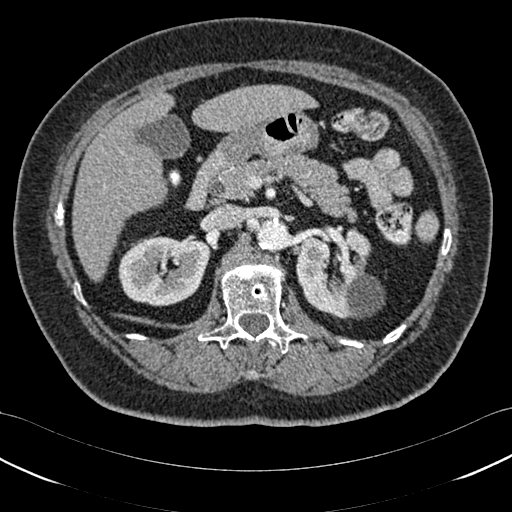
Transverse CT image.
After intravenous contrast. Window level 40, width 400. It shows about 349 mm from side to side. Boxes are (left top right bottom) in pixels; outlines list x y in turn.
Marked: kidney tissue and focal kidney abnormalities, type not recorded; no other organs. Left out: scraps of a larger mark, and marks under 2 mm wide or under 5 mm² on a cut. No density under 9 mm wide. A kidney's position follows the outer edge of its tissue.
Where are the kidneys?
Right kidney (118 236 212 308), at the level of its upper pole. Left kidney tissue: outline (351 230 356 230 369 242 370 254 369 256 364 257 367 258 365 265 365 271 368 274 359 274 348 288 347 309 354 316 352 319 343 319 336 317 328 312 321 311 314 307 307 300 304 294 304 290 299 283 296 271 296 263 298 260 298 249 301 247 301 245 308 238 317 239 329 248 329 258 326 258 325 261 323 261 323 263 321 263 327 265 325 272 327 281 329 284 333 283 337 285 343 279 342 274 340 273 340 268 352 266 352 265 348 265 351 264 353 258 356 258 356 254 359 253 356 250 351 250 347 248 349 242 348 234).
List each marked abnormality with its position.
- The left kidney has a lesion of 2.9 x 2.6 cm, posterolateral part, outline (358 274 373 277 380 284 384 292 383 303 380 310 369 316 353 316 347 310 348 287); about 10 HU inside, near water density, lower than the kidney tissue beside it (about 110 HU).
No lesion is recorded in the right kidney on this cut.